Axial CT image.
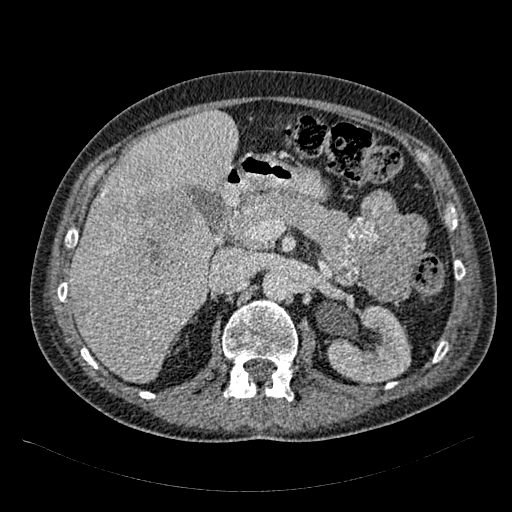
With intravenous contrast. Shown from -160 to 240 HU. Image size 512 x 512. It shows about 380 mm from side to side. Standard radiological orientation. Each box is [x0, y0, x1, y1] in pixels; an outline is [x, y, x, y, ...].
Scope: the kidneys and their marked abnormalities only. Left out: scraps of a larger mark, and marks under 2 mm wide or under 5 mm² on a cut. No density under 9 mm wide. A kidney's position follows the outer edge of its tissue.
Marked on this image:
The right kidney ends at about this level. Left kidney [325, 304, 414, 384], at the level of its middle third.
The left kidney shows no marked lesion here.